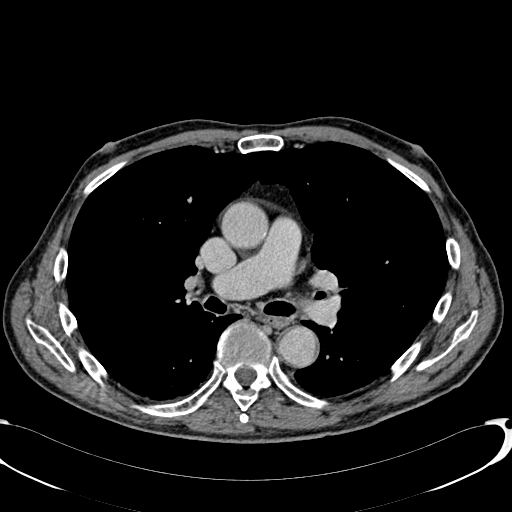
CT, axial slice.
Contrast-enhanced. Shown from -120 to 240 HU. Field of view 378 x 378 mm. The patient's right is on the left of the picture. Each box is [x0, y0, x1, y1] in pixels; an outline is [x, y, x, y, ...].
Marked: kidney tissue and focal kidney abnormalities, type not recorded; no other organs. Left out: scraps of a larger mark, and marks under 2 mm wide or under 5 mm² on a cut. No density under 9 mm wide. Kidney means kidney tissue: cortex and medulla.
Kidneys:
No kidney is on this slice, which lies about 17 cm above the level of the kidneys.